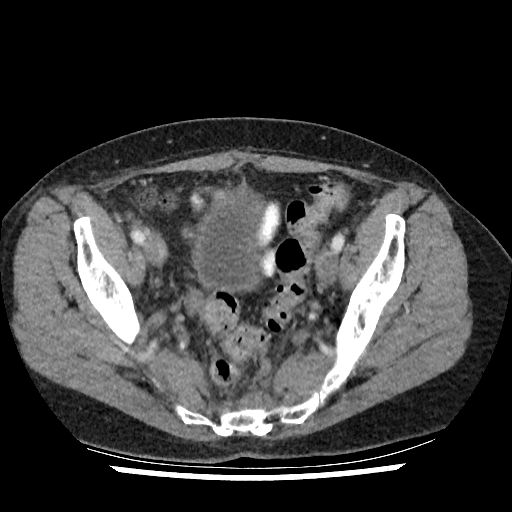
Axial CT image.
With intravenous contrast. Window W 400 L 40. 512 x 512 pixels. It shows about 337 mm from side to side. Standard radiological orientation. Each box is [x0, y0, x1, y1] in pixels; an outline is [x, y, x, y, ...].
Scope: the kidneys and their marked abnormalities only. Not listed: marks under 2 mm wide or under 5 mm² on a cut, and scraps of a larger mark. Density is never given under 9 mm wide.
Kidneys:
No kidney is on this slice, which lies roughly 12 cm below the level of the kidneys.